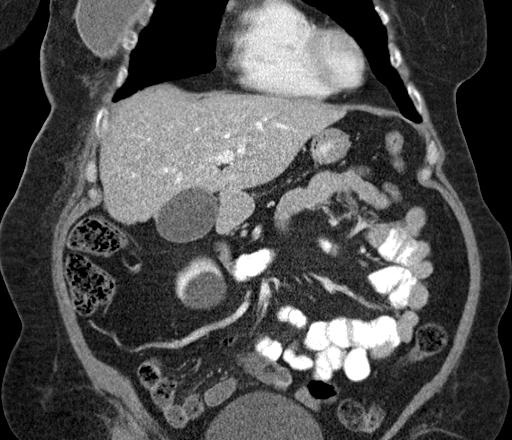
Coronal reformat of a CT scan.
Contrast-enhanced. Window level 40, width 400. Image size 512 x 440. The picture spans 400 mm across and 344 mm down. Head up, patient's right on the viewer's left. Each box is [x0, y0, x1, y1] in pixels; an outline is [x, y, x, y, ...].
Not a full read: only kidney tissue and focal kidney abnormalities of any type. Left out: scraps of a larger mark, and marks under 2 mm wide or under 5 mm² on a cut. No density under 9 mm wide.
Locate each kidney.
Right kidney tissue: outline [203, 260, 212, 261, 221, 271, 223, 279, 220, 279, 209, 273, 205, 273, 199, 275, 195, 277, 187, 285, 185, 290, 184, 299, 181, 299, 178, 293, 178, 280, 181, 273, 189, 267, 193, 262]. The left kidney is not seen on this cut.
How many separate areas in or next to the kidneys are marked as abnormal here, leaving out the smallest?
One.
- The right kidney has a focal lesion of 34 by 26 mm, at [183, 272, 227, 309]; about 10 HU inside, near water density, darker than the nearby kidney tissue (about 135 HU).